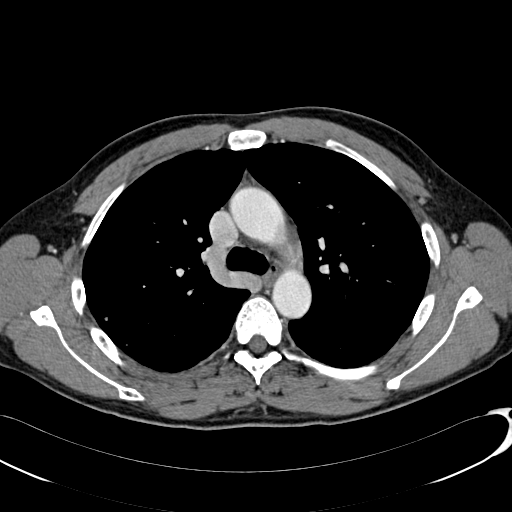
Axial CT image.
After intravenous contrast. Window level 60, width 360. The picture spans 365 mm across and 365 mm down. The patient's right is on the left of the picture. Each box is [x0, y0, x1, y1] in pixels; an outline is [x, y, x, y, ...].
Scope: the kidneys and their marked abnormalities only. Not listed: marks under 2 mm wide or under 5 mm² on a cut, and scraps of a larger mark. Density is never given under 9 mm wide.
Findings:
The slice lies above the level of the kidneys, by roughly 19 cm; no kidney tissue is cut.